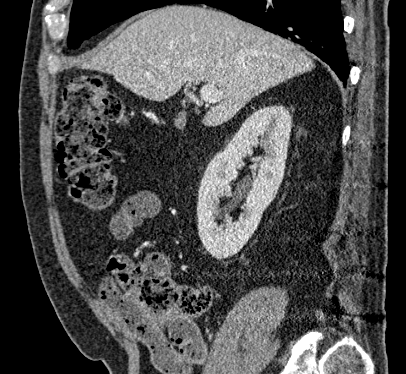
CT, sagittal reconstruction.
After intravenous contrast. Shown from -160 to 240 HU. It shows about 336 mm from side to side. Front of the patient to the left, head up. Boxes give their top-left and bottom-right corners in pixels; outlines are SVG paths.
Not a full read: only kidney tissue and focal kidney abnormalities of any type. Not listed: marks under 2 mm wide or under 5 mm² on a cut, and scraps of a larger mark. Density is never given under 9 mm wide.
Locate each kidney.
Right kidney tissue: x1=195 y1=102 x2=294 y2=262.
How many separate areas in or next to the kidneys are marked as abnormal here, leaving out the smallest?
None.
No focal abnormality is marked in the right kidney on this image.